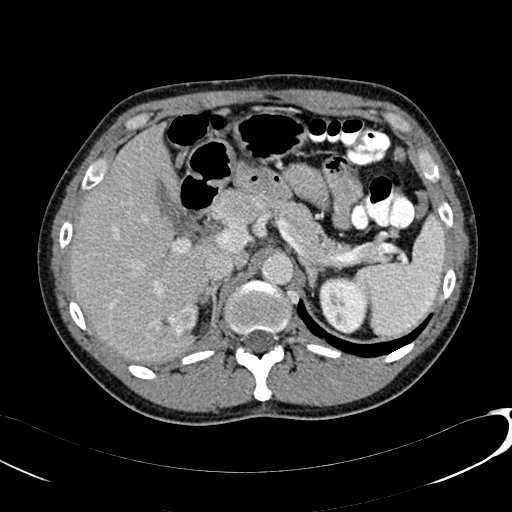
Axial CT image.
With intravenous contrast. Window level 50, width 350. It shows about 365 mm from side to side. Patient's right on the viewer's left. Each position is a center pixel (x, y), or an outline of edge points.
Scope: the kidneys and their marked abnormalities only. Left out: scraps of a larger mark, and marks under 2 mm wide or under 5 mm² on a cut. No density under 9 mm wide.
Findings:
Right kidney tissue: outline (195, 306) (197, 307) (197, 319) (196, 323) (192, 329) (189, 331) (175, 332) (169, 327) (169, 319) (174, 313) (183, 311), cut through its upper pole. Left kidney tissue: outline (328, 279) (346, 279) (347, 281) (355, 283) (359, 288) (362, 288) (362, 291) (365, 293) (366, 301) (368, 302) (368, 310) (366, 311) (365, 323) (359, 330) (352, 332) (351, 334) (345, 334) (344, 332) (338, 331) (336, 328) (332, 327) (328, 323) (327, 318) (324, 316) (320, 300) (321, 286), cut through its upper pole.
No focal abnormality is marked in either kidney on this image.